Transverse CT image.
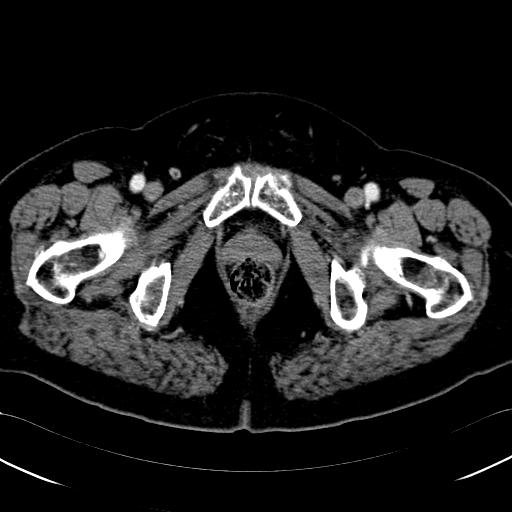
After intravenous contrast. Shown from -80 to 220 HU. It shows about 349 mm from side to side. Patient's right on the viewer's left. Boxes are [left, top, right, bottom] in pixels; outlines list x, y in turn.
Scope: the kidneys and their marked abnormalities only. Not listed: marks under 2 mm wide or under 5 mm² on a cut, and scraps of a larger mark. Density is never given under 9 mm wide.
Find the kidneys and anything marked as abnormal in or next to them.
No kidney is on this slice, which lies about 18 cm below the level of the kidneys.